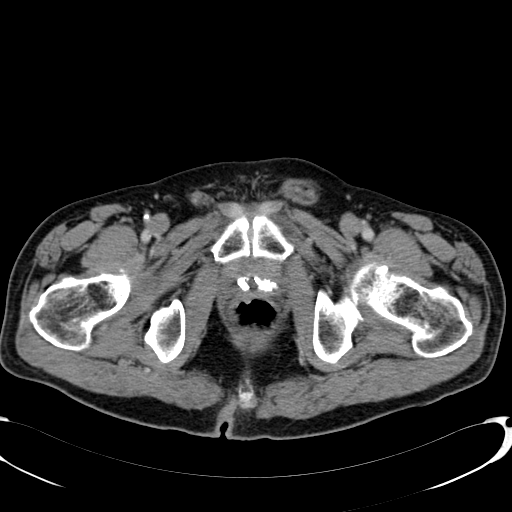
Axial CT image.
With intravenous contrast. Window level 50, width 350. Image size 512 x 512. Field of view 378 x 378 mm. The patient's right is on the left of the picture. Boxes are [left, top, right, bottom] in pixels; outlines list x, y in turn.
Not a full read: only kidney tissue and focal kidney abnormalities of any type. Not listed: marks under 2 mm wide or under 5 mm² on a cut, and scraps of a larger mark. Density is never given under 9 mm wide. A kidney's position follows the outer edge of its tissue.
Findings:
This slice is about 17 cm below the level of the kidneys and shows no kidney.